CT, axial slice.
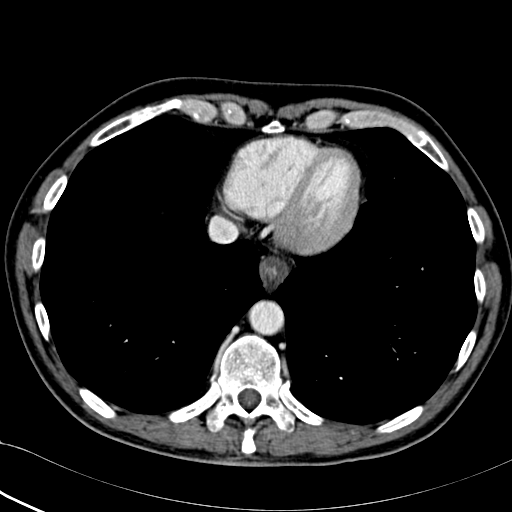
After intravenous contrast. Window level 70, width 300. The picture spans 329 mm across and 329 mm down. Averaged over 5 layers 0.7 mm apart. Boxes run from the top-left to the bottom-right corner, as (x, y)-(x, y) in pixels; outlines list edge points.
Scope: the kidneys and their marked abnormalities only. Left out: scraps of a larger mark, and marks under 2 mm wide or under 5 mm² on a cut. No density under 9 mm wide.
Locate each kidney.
The slice lies above the level of the kidney, by roughly 5 cm; no kidney tissue is cut.
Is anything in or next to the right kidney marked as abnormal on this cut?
No.
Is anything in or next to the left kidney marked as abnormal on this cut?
No.